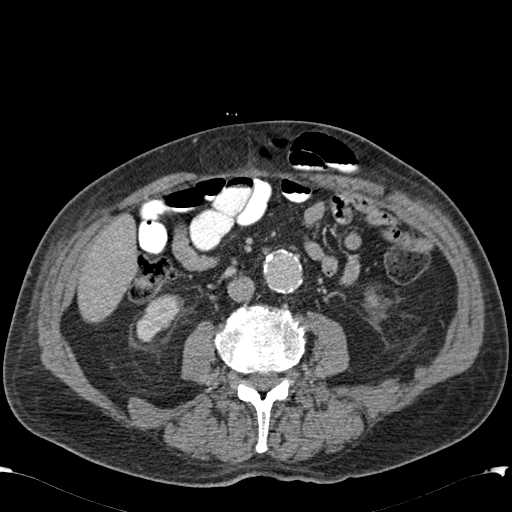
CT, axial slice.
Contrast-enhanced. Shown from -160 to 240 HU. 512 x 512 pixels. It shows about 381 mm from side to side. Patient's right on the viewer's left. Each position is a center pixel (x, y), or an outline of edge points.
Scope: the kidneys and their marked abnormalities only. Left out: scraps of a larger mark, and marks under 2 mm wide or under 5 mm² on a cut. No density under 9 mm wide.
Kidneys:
Right kidney tissue: outline (162, 296) (174, 296) (178, 299) (178, 312) (163, 330) (156, 333) (155, 337) (150, 342) (144, 342) (139, 338) (135, 326) (144, 317) (145, 310) (149, 304); the slice crosses its lower pole. Left kidney tissue: center (373, 301).
No focal abnormality is marked in the left kidney on this image.